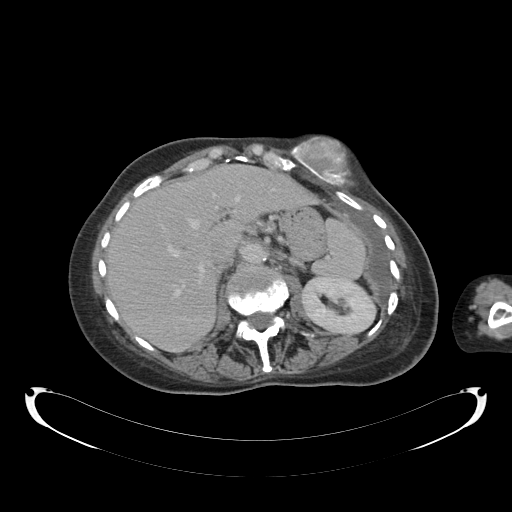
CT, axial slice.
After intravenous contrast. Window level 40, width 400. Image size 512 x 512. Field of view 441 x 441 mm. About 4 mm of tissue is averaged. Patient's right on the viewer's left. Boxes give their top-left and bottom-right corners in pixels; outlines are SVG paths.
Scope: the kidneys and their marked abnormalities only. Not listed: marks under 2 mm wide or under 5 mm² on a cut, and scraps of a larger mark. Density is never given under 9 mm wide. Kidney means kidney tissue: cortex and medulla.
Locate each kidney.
The right kidney is not seen on this cut. Left kidney tissue: x1=300 y1=275 x2=379 y2=337.
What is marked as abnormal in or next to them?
9 mm focal lesion of the left kidney, at x1=336 y1=296 x2=347 y2=306.